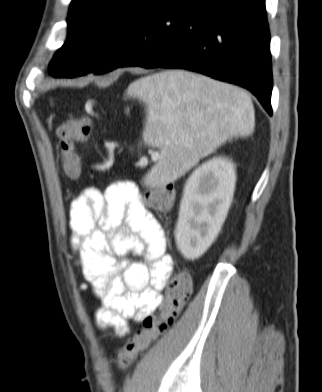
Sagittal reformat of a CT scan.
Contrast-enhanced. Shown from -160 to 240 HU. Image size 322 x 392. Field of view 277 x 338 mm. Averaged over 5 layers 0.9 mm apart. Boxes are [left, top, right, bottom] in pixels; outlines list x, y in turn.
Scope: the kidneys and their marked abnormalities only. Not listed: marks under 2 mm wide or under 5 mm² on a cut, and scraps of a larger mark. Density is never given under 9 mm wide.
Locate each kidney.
Left kidney tissue: outline [213, 158, 226, 158, 231, 160, 235, 166, 236, 183, 233, 202, 219, 235, 212, 245, 198, 259, 189, 260, 186, 259, 179, 252, 175, 239, 175, 228, 178, 220, 179, 208, 185, 184, 191, 174, 199, 166].
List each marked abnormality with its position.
No focal lesion is recorded in the left kidney on this cut.